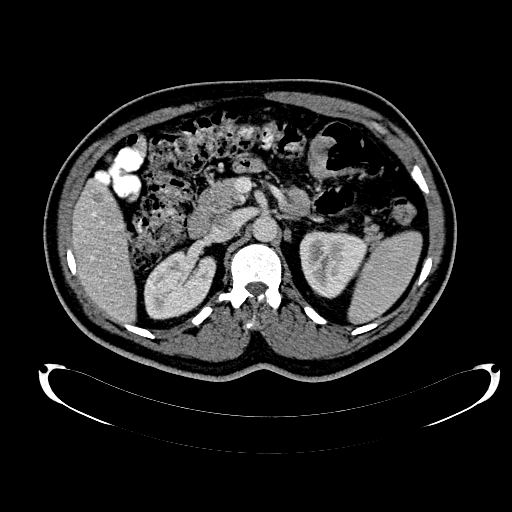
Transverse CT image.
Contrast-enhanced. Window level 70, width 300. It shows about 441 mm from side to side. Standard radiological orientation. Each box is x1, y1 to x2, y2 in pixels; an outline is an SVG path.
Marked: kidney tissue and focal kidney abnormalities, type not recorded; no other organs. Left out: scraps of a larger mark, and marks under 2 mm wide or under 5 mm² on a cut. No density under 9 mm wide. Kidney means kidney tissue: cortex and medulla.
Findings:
Right kidney tissue: outline M178 252L184 253L186 258L188 259V277L186 274L183 280L185 282L187 283L188 280L194 274L197 262L209 257L213 259L215 263L214 278L206 296L198 306L189 312L184 313V315L165 319H155L149 315L145 307L146 282L155 267L171 255Z; the slice crosses its interpolar region. Left kidney tissue: outline M312 232L354 236L361 239L366 245V253L359 267L350 278L345 288L337 296L325 297L318 294L310 287L309 283L305 279L301 263L300 245L304 237Z, cut through its upper pole.
No focal abnormality is marked in the right kidney on this image.